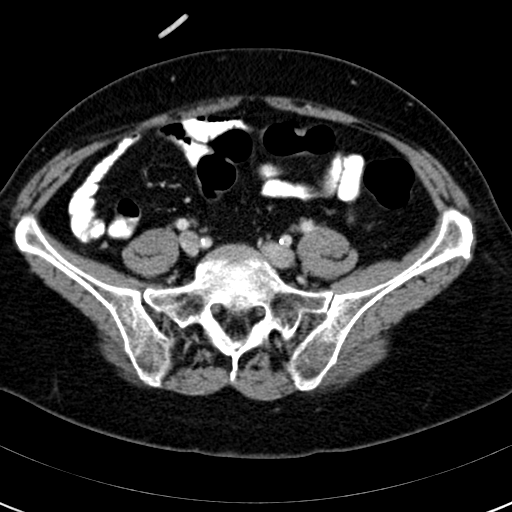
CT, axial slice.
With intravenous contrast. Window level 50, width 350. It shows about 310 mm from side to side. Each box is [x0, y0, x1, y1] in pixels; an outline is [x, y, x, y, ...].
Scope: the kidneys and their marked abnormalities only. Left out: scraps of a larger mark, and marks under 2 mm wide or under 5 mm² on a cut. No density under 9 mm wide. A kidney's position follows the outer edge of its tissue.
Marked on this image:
This slice is roughly 9 cm below the level of the kidneys and shows no kidney.